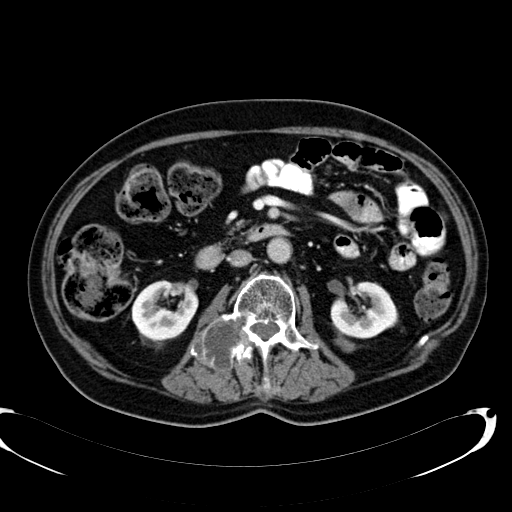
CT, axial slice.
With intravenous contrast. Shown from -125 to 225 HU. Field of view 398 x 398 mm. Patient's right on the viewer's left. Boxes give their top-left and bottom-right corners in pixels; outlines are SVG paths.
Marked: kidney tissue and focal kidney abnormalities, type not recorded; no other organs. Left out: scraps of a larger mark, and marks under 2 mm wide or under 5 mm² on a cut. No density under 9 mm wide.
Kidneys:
Right kidney x1=130 y1=279 x2=200 y2=342. The left renal parenchyma is at x1=329 y1=280 x2=400 y2=340.
Focal lesion of the left kidney, posteromedial part, 25 mm, at x1=331 y1=324 x2=356 y2=353; mean about 35 HU, lower than the kidney tissue beside it (about 185 HU).
The right kidney shows no marked focal lesion here.